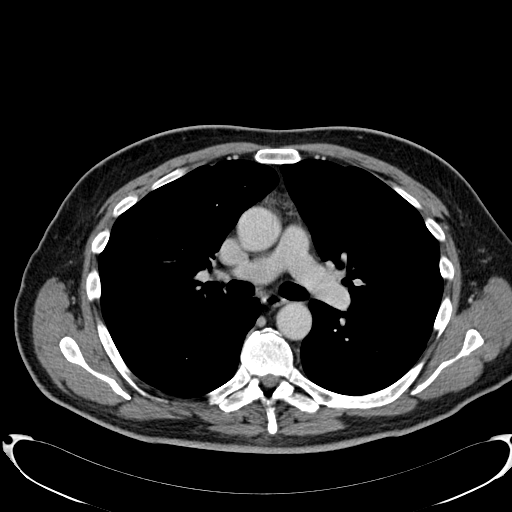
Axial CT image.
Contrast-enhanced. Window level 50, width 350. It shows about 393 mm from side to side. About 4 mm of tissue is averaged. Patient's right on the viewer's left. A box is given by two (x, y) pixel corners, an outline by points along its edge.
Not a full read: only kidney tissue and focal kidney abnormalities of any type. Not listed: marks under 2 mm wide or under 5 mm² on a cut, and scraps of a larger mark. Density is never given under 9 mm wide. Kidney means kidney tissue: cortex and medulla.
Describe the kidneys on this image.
No kidney is on this slice, which lies roughly 18 cm above the level of the kidneys.